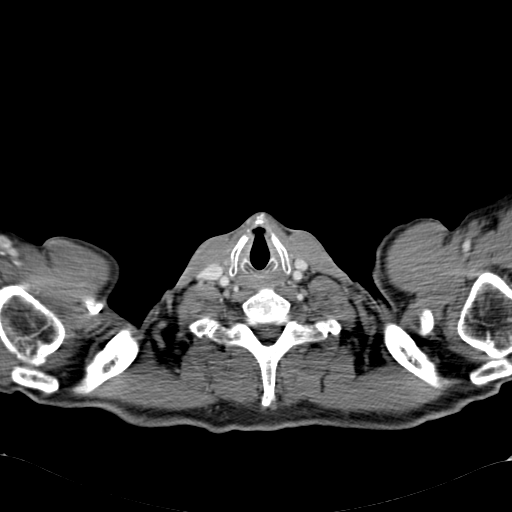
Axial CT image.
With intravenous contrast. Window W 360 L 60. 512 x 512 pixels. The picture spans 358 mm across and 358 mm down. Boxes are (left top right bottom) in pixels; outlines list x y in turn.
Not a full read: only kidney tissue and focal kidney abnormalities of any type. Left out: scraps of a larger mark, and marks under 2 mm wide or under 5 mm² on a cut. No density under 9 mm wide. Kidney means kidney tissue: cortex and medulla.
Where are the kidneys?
No kidney is on this slice, which lies about 29 cm above the level of the kidney.
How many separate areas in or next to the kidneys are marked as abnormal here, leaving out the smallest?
None.